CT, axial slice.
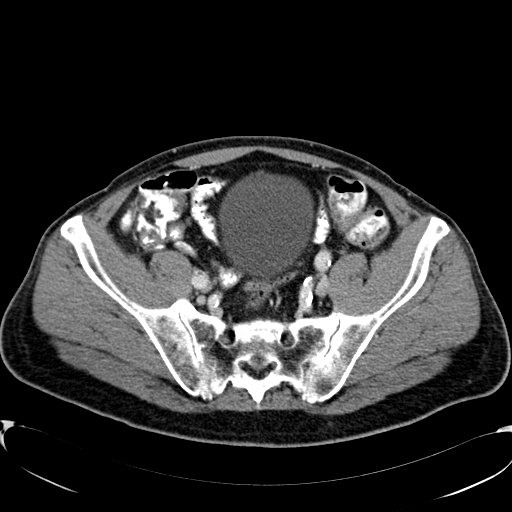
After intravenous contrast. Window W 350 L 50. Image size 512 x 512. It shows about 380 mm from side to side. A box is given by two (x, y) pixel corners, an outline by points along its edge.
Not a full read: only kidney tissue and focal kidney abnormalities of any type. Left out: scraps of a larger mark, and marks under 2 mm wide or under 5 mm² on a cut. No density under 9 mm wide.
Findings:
No kidney is on this slice, which lies roughly 10 cm below the level of the kidney.